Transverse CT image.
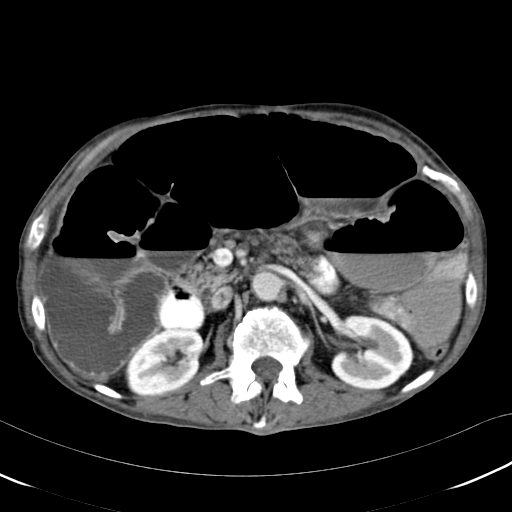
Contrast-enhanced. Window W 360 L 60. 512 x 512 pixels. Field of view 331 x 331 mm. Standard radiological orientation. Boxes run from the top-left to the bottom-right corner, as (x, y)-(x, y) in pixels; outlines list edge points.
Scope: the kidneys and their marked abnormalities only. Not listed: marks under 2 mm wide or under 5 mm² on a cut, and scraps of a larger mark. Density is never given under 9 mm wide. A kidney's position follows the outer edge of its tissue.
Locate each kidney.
The right renal parenchyma is at (127, 329)-(205, 396). Left kidney (331, 314)-(415, 391); the slice crosses its middle third.
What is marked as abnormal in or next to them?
No lesion is recorded in either kidney on this cut.